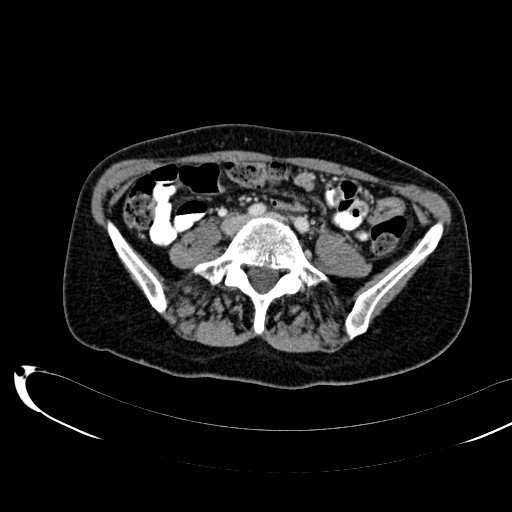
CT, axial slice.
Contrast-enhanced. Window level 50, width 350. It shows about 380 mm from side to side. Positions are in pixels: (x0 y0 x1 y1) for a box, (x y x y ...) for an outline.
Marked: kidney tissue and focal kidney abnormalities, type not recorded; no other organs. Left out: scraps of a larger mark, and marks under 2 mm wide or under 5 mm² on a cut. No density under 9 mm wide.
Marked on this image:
No kidney is on this slice, which lies about 5 cm below the level of the kidneys.